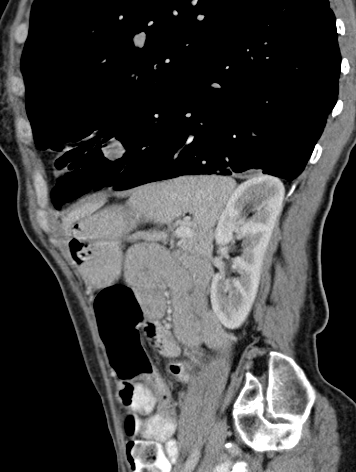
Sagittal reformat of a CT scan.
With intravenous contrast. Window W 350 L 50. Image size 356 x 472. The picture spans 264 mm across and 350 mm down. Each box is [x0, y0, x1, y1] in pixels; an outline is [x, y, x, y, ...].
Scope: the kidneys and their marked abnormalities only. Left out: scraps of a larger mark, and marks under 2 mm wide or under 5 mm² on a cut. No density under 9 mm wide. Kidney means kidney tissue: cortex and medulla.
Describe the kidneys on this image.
Left kidney [209, 174, 287, 331].
The left kidney shows no marked lesion here.